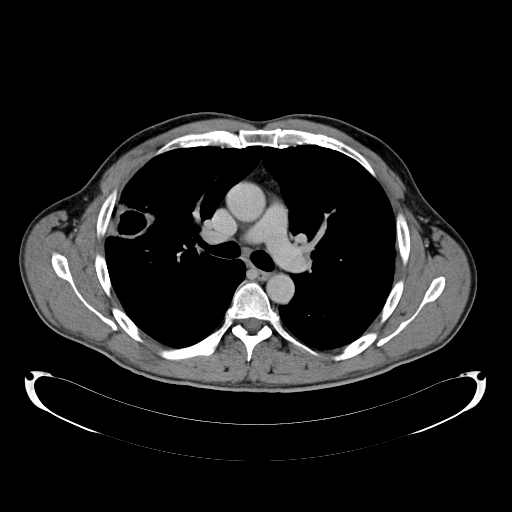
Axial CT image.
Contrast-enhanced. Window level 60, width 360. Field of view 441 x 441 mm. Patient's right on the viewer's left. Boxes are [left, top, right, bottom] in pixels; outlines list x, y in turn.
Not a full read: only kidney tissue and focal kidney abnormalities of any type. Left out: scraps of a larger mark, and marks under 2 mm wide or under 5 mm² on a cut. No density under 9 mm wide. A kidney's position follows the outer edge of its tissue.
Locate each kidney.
The slice lies above the level of the kidneys, by about 18 cm; no kidney tissue is cut.
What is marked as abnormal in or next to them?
None.